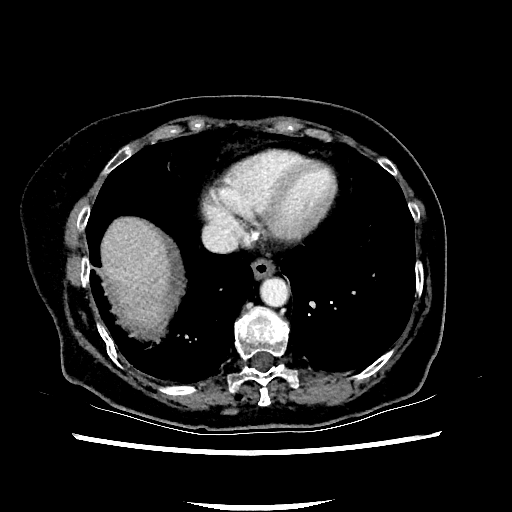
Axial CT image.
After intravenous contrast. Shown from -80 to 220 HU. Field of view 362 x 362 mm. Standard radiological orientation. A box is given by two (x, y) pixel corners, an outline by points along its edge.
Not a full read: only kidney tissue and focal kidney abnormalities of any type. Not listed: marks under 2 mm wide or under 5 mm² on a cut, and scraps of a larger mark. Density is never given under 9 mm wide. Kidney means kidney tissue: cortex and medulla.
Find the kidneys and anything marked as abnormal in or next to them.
This slice is about 7 cm above the level of the kidneys and shows no kidney.